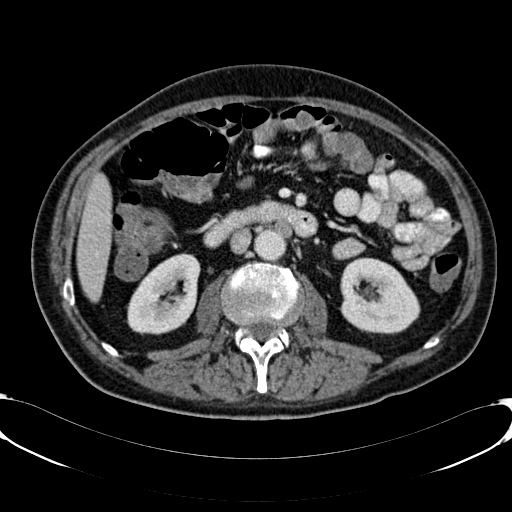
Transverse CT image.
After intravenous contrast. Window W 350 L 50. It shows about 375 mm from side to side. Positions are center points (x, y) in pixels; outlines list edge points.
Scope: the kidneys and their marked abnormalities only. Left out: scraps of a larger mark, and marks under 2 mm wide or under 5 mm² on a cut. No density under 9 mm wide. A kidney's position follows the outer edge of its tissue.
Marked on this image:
Right kidney tissue: outline (179, 255) (194, 256) (200, 264) (200, 273) (197, 281) (197, 298) (192, 314) (180, 327) (165, 334) (147, 334) (132, 329) (128, 321) (128, 308) (134, 293) (145, 277) (150, 274) (159, 264) (174, 256). Left kidney tissue: outline (361, 258) (376, 258) (390, 264) (402, 275) (410, 289) (415, 294) (419, 303) (420, 314) (416, 320) (406, 329) (398, 333) (392, 334) (366, 331) (355, 326) (347, 320) (342, 314) (342, 304) (344, 297) (341, 293) (341, 275) (348, 264).
No focal abnormality is marked in the left kidney on this image.